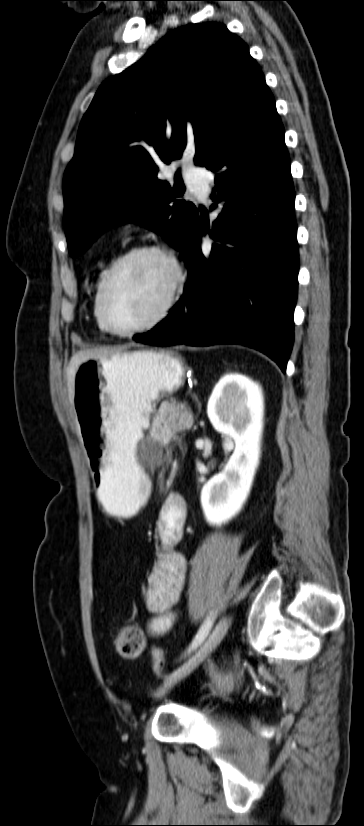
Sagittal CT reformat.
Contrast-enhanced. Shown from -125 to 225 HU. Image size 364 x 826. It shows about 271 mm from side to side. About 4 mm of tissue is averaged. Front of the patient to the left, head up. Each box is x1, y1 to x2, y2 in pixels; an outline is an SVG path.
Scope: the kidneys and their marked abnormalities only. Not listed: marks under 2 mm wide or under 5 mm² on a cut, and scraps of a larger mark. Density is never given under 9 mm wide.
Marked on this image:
Left kidney tissue: outline M230 372L242 373L249 377L259 385L262 393L263 417L261 443L259 446V460L249 493L241 509L227 521L219 524H212L207 520L203 511L201 502L202 489L211 478L223 469L230 459L234 452L235 441L232 437H228L225 433L216 431L214 429L208 417L207 406L208 400L211 396L212 390L216 383L225 373Z.
The left kidney shows no marked focal lesion here.